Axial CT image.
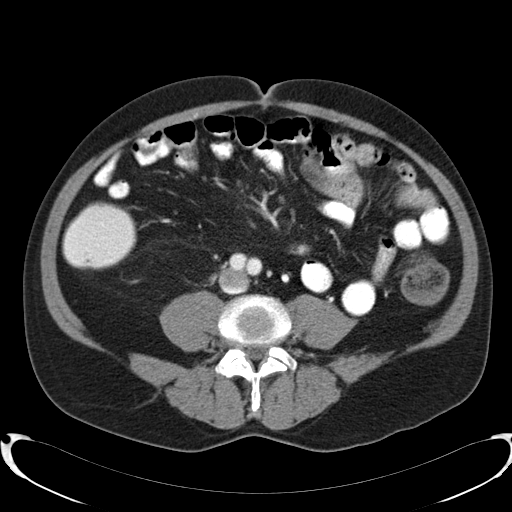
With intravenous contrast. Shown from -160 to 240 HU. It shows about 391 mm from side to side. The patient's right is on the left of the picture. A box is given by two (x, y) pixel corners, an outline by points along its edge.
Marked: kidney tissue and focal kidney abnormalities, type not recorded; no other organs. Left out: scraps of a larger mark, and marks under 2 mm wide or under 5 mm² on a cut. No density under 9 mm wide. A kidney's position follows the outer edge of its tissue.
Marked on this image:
This slice is less than 3 cm below the level of the kidney and shows no kidney.